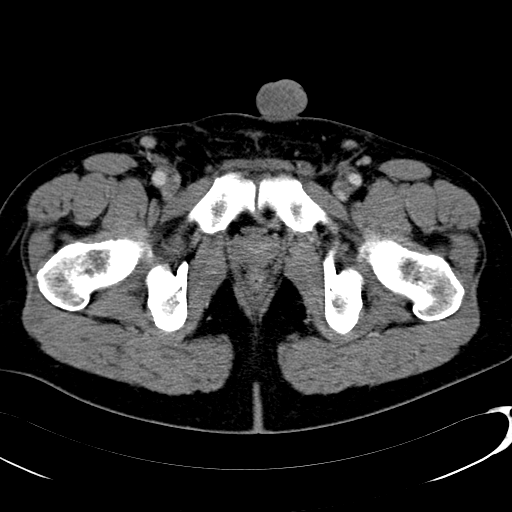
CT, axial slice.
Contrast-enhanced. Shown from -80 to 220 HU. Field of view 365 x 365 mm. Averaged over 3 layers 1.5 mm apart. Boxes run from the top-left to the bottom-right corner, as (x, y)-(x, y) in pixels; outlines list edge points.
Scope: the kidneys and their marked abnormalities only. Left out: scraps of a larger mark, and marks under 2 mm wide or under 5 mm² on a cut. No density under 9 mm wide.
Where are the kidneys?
The slice lies below the level of the kidneys, by roughly 22 cm; no kidney tissue is cut.
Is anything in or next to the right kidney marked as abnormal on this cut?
No.
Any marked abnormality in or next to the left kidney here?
No.